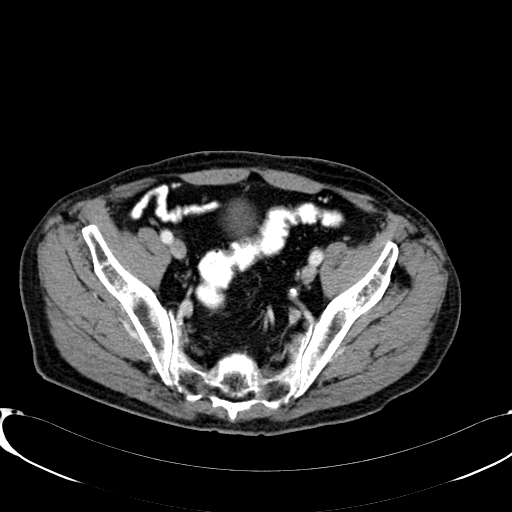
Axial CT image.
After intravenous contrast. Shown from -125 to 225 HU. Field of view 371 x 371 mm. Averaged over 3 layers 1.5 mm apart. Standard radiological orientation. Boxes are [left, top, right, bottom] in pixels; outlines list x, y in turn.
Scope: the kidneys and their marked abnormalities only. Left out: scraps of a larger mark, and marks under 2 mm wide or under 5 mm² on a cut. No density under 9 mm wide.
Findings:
The slice lies below the level of the kidneys, by about 12 cm; no kidney tissue is cut.